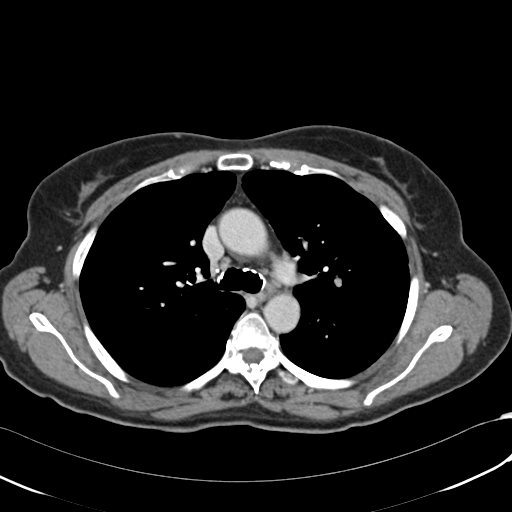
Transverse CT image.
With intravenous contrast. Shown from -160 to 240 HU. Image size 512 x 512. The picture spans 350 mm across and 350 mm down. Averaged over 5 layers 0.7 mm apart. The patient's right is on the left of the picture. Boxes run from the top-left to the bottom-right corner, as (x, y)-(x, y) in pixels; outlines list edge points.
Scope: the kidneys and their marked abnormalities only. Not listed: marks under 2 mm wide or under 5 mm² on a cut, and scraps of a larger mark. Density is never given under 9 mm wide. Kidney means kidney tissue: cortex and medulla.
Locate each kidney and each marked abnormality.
The slice lies above the level of the kidneys, by roughly 18 cm; no kidney tissue is cut.